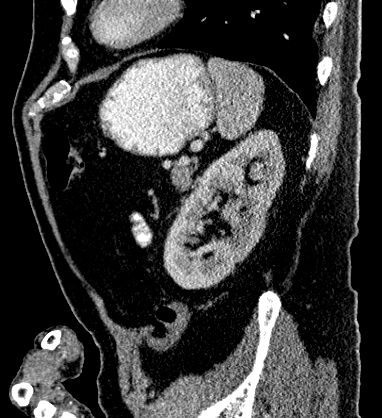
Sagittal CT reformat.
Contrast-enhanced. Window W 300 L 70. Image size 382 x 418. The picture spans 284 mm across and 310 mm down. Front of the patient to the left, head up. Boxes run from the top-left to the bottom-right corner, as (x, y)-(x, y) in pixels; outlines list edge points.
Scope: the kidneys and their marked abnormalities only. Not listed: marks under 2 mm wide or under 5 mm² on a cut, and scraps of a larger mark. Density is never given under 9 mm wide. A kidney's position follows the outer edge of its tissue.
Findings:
The left renal parenchyma is at (162, 129)-(287, 291).
No focal abnormality is marked in the left kidney on this image.